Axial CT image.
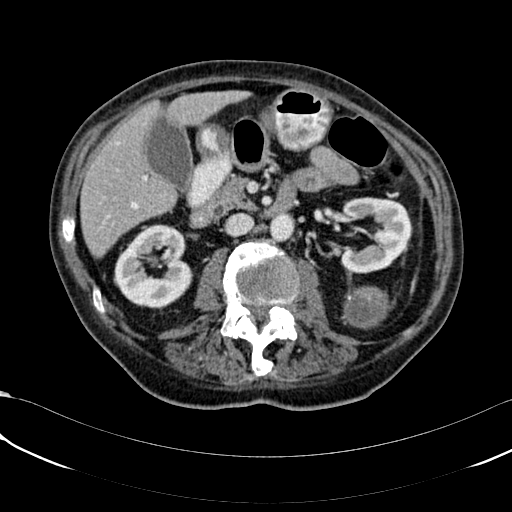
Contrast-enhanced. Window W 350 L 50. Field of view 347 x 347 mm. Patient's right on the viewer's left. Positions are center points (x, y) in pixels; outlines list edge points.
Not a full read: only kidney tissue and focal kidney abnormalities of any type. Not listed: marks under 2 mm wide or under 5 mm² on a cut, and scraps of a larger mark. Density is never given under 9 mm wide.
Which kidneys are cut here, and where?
Right kidney tissue: outline (152, 226) (171, 227) (172, 229) (176, 229) (183, 236) (184, 251) (181, 255) (180, 259) (186, 264) (187, 268) (192, 274) (192, 280) (190, 281) (189, 288) (176, 301) (162, 308) (151, 308) (147, 305) (139, 305) (135, 302) (128, 300) (122, 294) (120, 287) (115, 282) (115, 266) (122, 252) (143, 230). Left kidney tissue: outline (361, 198) (384, 199) (400, 205) (406, 211) (411, 225) (411, 236) (406, 249) (390, 266) (381, 269) (377, 272) (373, 272) (372, 272) (374, 274) (352, 274) (352, 272) (349, 272) (341, 264) (342, 254) (344, 253) (344, 251) (363, 251) (366, 250) (372, 242) (370, 236) (374, 229) (372, 223) (374, 221) (371, 218) (354, 219) (348, 217) (343, 213) (343, 208) (345, 205).
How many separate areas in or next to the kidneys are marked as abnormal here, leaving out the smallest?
One.
- The left kidney has a focal lesion of 32 x 26 mm, posterior part, at center (367, 308); separate from the kidney tissue on this cut, joined to it elsewhere; attenuation near 40 HU.
No focal lesion is recorded in the right kidney on this cut.